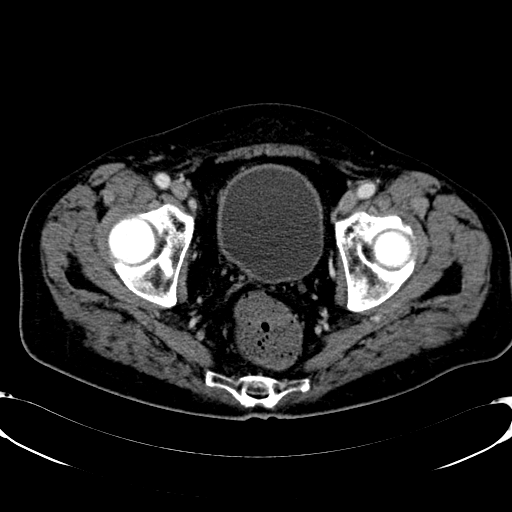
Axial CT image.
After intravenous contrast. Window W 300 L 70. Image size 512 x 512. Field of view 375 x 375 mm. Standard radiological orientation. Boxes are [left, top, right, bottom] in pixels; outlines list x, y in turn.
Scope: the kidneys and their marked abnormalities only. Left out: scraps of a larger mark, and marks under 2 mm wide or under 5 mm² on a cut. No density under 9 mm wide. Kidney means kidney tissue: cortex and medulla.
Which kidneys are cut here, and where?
The slice lies below the level of the kidneys, by roughly 15 cm; no kidney tissue is cut.
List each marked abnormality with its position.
None.